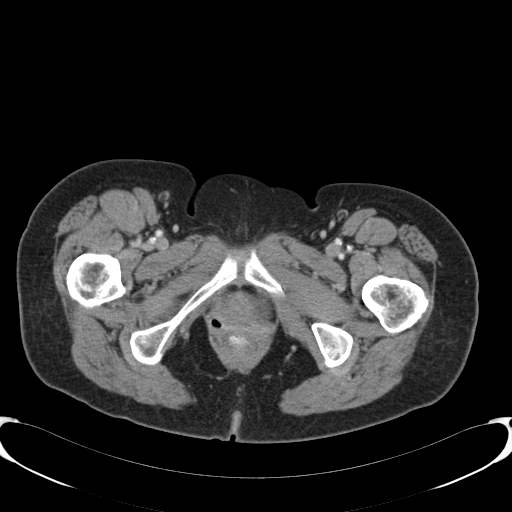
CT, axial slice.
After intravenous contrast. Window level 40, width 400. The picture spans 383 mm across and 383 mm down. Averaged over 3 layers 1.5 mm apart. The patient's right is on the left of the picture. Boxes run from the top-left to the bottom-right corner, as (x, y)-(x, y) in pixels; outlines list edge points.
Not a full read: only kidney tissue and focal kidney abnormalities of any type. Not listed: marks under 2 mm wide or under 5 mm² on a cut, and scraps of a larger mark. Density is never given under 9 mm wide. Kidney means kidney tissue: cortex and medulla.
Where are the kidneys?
The slice lies below the level of the kidneys, by about 20 cm; no kidney tissue is cut.
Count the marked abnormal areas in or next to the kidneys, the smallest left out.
None.